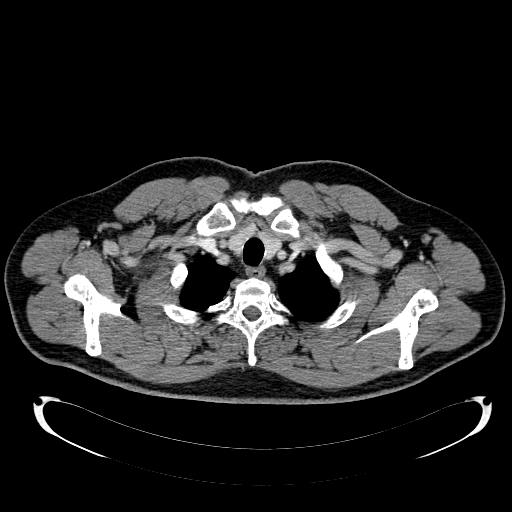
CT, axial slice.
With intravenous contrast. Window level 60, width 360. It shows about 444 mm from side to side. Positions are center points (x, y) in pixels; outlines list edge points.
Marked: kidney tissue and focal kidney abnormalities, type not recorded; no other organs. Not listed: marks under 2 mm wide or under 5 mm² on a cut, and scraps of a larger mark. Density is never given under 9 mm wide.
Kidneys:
The slice lies above the level of the kidneys, by about 27 cm; no kidney tissue is cut.